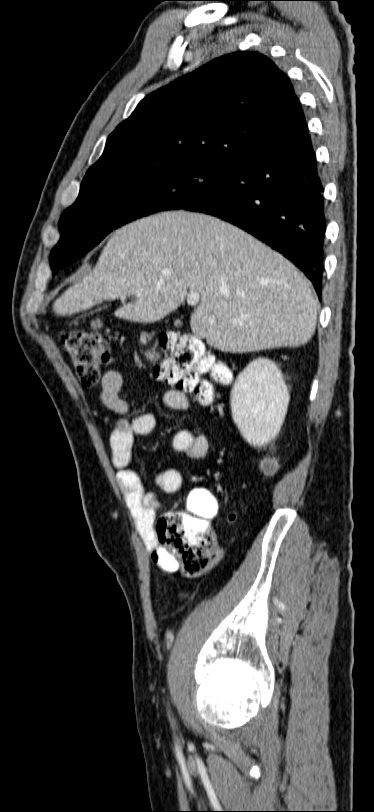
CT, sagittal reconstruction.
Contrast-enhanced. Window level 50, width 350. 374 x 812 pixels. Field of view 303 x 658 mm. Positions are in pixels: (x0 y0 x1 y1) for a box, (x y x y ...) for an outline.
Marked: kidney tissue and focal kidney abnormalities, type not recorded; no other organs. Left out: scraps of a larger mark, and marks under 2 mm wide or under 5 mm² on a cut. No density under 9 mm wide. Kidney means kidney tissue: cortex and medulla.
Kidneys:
Right kidney (229 359 290 446).
No abnormality is recorded in the right kidney on this cut.